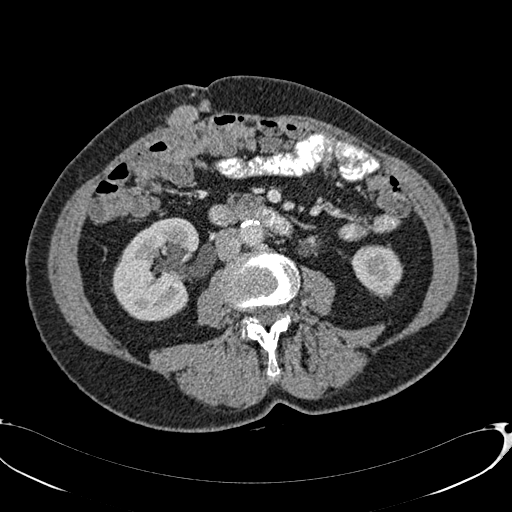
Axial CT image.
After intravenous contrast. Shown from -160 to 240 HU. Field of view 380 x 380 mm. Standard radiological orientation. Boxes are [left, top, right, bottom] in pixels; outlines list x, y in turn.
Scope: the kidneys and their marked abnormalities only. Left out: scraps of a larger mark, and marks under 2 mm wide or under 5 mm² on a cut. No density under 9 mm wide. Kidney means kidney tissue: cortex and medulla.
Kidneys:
Right kidney tissue: outline [166, 219, 184, 219, 190, 223, 197, 232, 199, 237, 198, 247, 196, 250, 192, 252, 187, 250, 182, 242, 171, 242, 162, 247, 154, 259, 150, 262, 150, 272, 158, 280, 161, 280, 165, 274, 173, 275, 181, 279, 186, 288, 188, 303, 180, 311, 160, 321, 147, 321, 144, 319, 134, 318, 126, 311, 117, 298, 116, 288, 114, 285, 116, 266, 127, 247, 142, 230, 147, 230, 158, 221]. Left kidney tissue: outline [371, 247, 377, 247, 384, 251, 393, 252, 398, 258, 402, 275, 400, 281, 396, 285, 395, 290, 392, 293, 377, 295, 369, 288, 364, 286, 360, 281, 359, 277, 357, 276, 355, 269, 355, 253, 358, 250, 359, 253, 361, 250, 365, 250], at the level of its lower pole.
No lesion is recorded in either kidney on this cut.